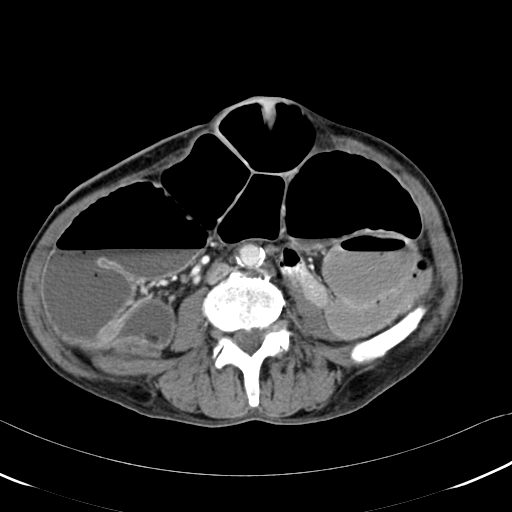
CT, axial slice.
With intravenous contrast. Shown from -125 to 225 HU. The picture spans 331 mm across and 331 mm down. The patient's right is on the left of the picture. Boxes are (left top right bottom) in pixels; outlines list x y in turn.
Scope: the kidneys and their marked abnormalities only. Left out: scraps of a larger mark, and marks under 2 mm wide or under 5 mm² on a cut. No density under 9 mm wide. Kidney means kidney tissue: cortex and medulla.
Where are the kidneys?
This slice is about 4 cm below the level of the kidneys and shows no kidney.
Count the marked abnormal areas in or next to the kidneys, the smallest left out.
None.